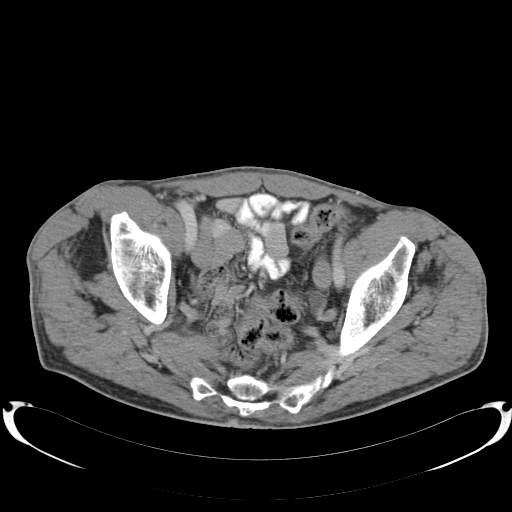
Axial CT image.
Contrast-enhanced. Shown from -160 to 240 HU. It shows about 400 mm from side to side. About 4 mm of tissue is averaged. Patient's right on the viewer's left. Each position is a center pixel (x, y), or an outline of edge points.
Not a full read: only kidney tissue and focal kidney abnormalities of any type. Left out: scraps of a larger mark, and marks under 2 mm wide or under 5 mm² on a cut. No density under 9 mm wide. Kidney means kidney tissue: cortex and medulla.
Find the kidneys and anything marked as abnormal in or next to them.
The slice lies below the level of the kidneys, by roughly 10 cm; no kidney tissue is cut.